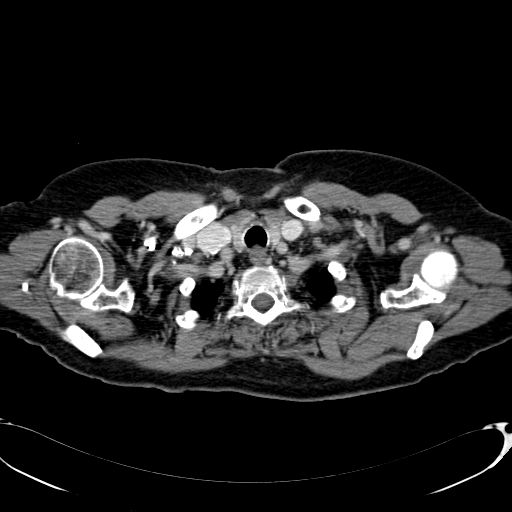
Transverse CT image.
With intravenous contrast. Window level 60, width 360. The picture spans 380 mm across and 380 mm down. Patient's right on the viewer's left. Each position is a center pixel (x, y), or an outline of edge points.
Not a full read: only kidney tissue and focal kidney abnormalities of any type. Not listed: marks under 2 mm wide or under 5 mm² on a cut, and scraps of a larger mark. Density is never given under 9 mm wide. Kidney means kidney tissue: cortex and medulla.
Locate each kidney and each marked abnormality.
No kidney is on this slice, which lies about 25 cm above the level of the kidneys.